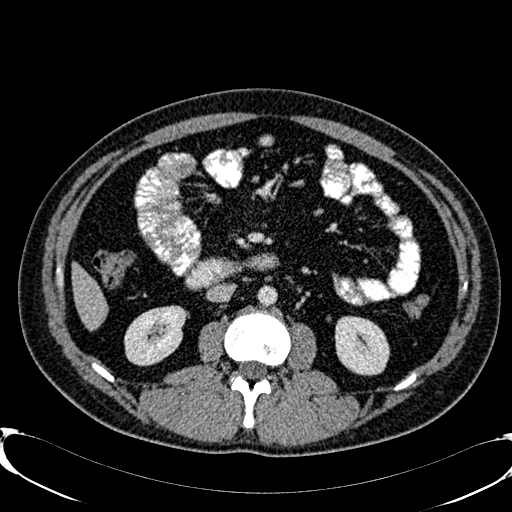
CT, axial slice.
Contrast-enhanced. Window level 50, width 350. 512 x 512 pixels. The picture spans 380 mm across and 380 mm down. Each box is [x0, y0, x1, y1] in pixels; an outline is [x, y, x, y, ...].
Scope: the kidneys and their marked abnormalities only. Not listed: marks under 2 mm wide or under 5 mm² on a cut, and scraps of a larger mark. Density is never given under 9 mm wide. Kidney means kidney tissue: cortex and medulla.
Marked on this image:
Right kidney tissue: outline [168, 306, 179, 306, 186, 313, 185, 323, 182, 327, 183, 339, 182, 337, 181, 341, 179, 342, 179, 345, 174, 352, 172, 352, 162, 360, 150, 365, 136, 364, 135, 362, 126, 358, 124, 336, 132, 322, 141, 314, 146, 313, 150, 309]; the slice crosses its lower pole. Left kidney tissue: outline [344, 317, 361, 317, 367, 319, 368, 321, 375, 323, 383, 331, 388, 344, 389, 356, 384, 369, 380, 373, 376, 375, 361, 375, 353, 372, 338, 357, 335, 348, 335, 327, 338, 321]; the slice crosses its lower pole.
No focal abnormality is marked in either kidney on this image.